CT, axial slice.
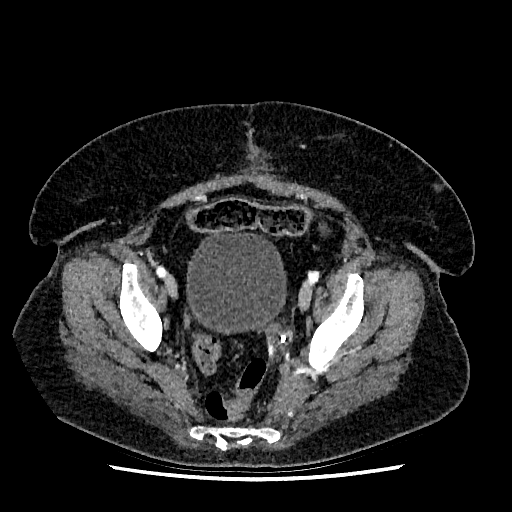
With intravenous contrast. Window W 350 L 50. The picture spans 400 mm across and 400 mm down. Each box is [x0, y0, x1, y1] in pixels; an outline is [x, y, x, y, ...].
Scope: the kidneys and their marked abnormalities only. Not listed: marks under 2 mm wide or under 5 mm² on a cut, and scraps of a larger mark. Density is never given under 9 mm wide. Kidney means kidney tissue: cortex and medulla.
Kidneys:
No kidney is on this slice, which lies about 10 cm below the level of the kidneys.